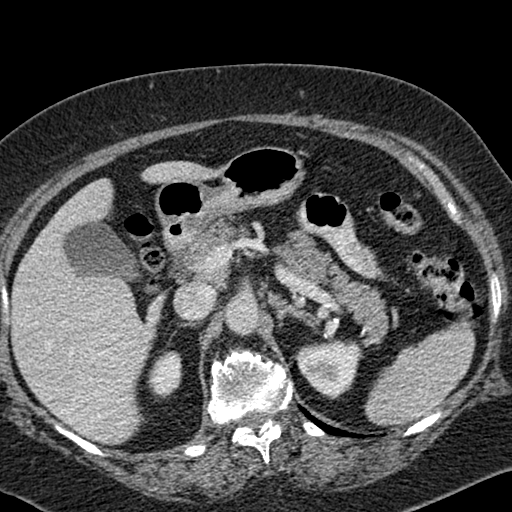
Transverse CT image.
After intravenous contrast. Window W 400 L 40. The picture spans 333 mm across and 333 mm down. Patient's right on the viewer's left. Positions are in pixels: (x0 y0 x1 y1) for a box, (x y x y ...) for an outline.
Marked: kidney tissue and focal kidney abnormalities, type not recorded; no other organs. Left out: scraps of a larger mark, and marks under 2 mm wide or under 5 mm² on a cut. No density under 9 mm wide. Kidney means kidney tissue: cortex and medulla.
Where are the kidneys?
Right kidney (146 350 183 399); the slice crosses its upper third. Left kidney (295 341 363 399), at the level of its upper third.
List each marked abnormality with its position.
- Left renal focal abnormality, at (306 363 322 375); only its edge is cut here.
The right kidney shows no marked focal abnormality here.